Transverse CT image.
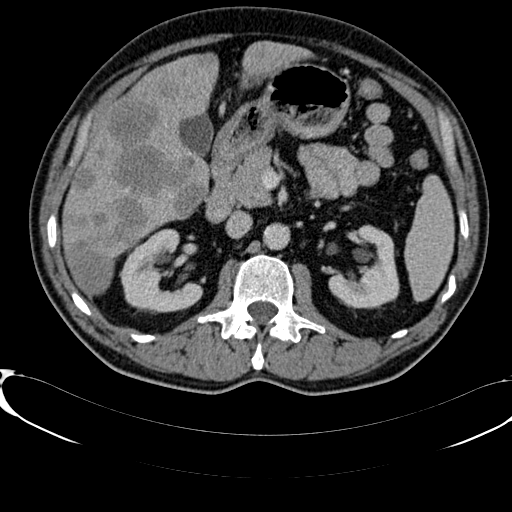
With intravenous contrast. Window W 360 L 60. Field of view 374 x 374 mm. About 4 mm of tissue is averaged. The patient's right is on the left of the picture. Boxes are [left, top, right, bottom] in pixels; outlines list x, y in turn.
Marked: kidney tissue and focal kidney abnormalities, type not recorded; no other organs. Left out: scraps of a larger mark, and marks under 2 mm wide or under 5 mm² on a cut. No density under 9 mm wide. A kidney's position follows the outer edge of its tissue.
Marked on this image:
The right renal parenchyma is at [120, 228, 203, 314]; the slice crosses its middle third. The left renal parenchyma is at [327, 224, 402, 310], cut through its middle third.
The right kidney shows no marked lesion here.